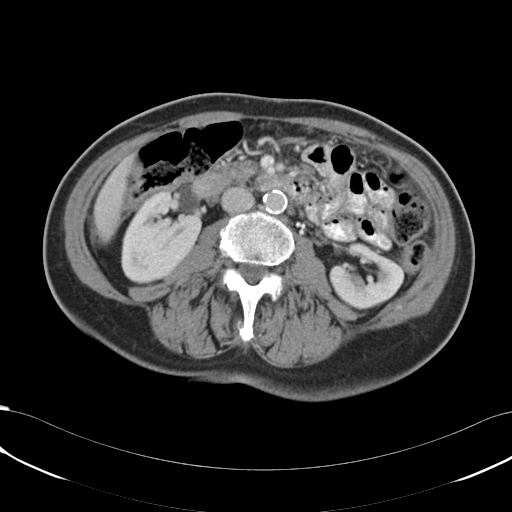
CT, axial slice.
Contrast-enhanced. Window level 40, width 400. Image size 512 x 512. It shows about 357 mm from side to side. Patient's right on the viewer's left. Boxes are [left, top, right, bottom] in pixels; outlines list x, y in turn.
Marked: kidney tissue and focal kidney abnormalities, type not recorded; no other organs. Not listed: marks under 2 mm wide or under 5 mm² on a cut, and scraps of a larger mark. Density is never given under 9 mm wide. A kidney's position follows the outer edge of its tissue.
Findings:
Right kidney [120, 190, 204, 285], cut through its middle third. Left kidney tissue: [328, 242, 405, 310], at the level of its middle third.
No focal abnormality is marked in either kidney on this image.